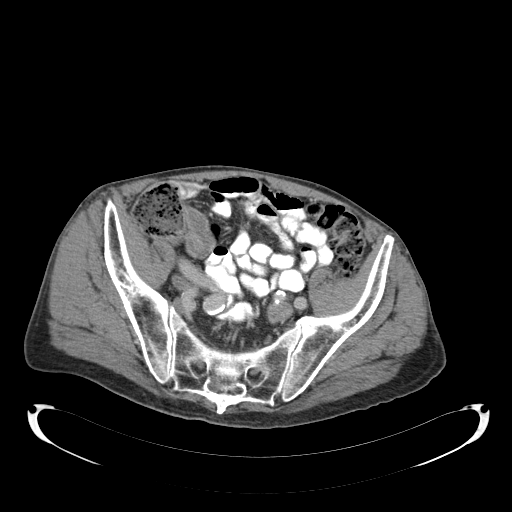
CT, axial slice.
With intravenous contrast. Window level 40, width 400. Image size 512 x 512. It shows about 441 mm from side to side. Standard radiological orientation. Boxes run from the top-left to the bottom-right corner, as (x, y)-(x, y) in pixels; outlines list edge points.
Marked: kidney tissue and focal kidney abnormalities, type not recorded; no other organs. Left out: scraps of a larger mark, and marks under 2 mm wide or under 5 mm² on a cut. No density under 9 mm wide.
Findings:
No kidney is on this slice, which lies about 6 cm below the level of the kidneys.